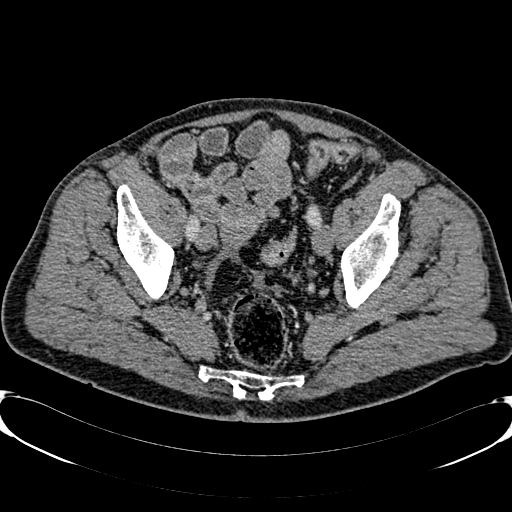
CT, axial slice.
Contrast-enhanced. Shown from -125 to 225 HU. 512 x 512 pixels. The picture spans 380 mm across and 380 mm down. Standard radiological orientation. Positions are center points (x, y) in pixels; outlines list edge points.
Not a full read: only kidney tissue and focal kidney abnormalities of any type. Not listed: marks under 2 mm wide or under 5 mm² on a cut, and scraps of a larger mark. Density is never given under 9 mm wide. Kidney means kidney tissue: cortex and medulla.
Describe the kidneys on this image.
No kidney is on this slice, which lies about 12 cm below the level of the kidneys.